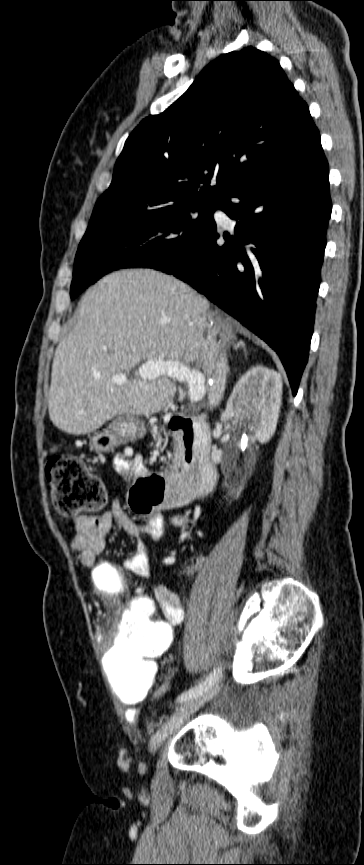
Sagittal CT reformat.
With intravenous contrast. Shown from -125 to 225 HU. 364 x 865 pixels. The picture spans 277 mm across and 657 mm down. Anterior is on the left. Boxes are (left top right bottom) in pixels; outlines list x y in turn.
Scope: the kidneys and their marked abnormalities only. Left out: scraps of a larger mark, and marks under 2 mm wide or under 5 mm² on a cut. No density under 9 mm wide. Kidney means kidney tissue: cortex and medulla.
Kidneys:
Right kidney tissue: (220 363 282 444).
No abnormality is recorded in the right kidney on this cut.